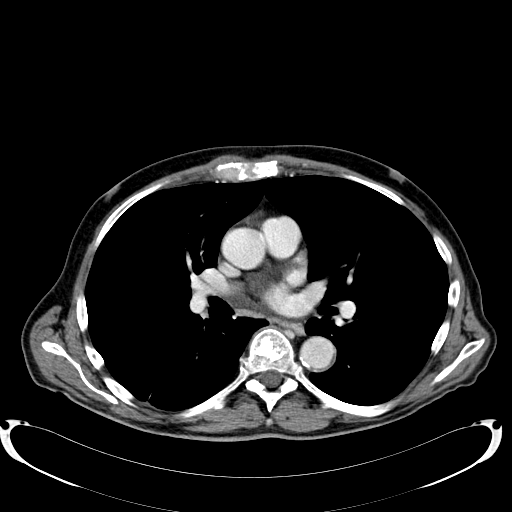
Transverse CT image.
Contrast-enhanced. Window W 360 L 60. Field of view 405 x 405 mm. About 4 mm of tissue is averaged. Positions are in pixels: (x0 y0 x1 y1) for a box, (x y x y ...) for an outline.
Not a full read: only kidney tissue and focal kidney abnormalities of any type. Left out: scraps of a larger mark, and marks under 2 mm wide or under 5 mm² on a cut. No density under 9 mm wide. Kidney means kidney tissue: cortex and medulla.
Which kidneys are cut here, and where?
The slice lies above the level of the kidney, by roughly 15 cm; no kidney tissue is cut.
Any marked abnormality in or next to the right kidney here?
No.
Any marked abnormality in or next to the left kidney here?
No.